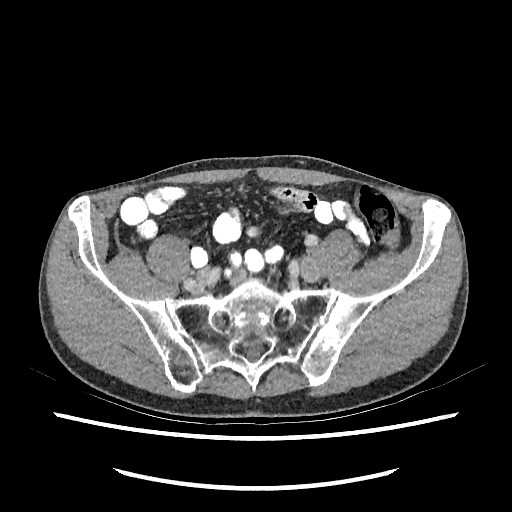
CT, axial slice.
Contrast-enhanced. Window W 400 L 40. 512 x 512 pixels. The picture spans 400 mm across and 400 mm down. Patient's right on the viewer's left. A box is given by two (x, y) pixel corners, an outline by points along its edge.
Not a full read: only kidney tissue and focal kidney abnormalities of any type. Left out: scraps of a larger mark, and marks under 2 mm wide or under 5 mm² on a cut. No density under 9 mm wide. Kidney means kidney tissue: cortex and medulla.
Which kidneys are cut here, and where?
This slice is roughly 10 cm below the level of the kidneys and shows no kidney.
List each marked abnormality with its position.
None.